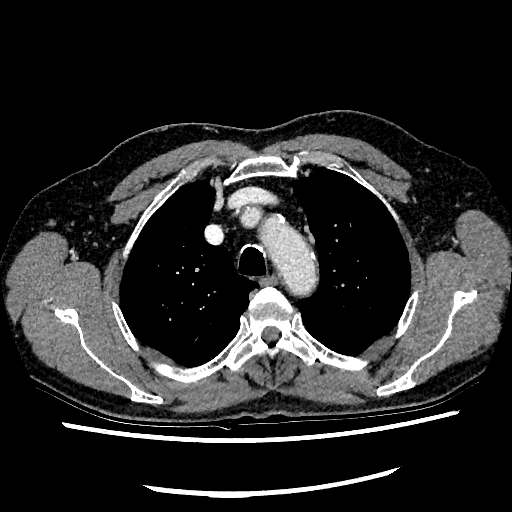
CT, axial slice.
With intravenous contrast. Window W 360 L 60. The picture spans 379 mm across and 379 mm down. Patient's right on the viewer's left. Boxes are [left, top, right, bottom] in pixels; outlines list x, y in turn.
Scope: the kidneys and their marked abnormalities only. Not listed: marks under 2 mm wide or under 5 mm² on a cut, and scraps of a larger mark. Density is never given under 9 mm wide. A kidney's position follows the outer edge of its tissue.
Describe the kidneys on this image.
No kidney is on this slice, which lies roughly 22 cm above the level of the kidneys.